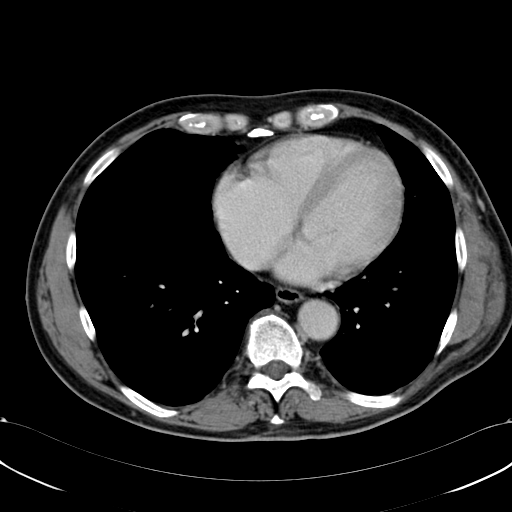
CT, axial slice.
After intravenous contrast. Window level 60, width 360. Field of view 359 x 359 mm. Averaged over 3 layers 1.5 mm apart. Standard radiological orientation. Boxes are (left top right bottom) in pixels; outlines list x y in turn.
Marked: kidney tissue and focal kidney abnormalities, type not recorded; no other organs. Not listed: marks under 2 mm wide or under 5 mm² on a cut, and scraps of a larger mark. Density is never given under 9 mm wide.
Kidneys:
No kidney is on this slice, which lies roughly 10 cm above the level of the kidneys.